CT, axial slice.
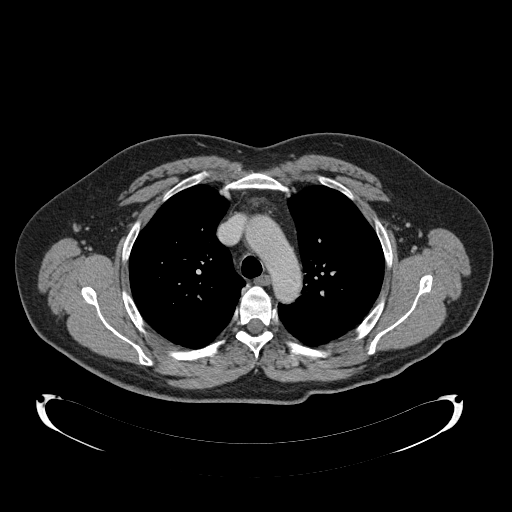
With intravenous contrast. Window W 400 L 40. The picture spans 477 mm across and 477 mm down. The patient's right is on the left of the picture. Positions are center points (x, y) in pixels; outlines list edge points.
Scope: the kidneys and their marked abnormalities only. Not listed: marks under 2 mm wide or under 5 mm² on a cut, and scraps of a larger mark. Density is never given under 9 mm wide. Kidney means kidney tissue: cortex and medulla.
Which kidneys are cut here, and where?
This slice is roughly 19 cm above the level of the kidneys and shows no kidney.
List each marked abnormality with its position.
None.